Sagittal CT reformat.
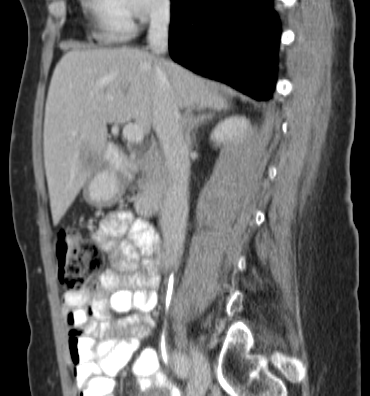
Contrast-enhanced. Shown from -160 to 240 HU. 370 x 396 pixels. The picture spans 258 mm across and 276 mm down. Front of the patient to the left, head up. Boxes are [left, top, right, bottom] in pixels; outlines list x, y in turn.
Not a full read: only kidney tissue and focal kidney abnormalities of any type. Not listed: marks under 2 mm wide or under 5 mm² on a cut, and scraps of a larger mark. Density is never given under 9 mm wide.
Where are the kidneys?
Right kidney tissue: outline [233, 115, 245, 117, 250, 123, 249, 130, 247, 133, 235, 140, 232, 140, 225, 144, 215, 144, 212, 139, 212, 134, 214, 130, 220, 122, 226, 120, 228, 117].
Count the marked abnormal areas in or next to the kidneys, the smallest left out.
None.
No focal abnormality is marked in the right kidney on this image.